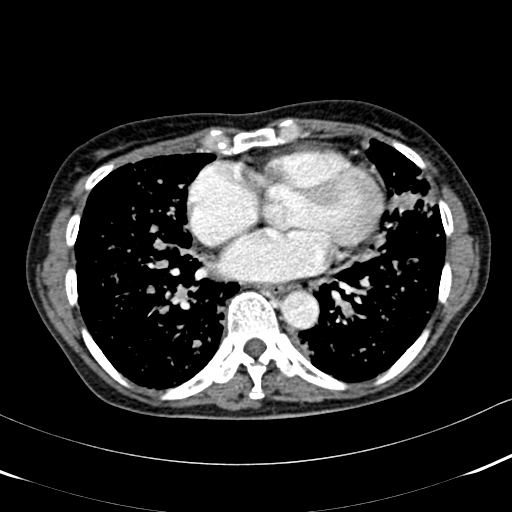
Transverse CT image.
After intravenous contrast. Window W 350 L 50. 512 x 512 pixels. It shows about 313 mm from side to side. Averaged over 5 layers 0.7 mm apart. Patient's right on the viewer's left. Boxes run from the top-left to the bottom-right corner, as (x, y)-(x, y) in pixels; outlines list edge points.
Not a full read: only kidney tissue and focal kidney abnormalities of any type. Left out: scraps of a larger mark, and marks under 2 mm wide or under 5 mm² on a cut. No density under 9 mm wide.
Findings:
This slice is about 7 cm above the level of the kidneys and shows no kidney.